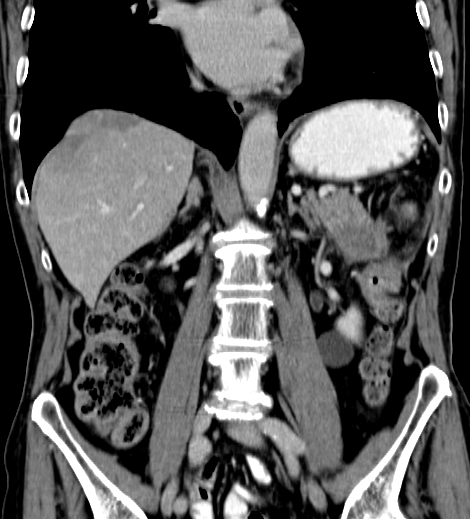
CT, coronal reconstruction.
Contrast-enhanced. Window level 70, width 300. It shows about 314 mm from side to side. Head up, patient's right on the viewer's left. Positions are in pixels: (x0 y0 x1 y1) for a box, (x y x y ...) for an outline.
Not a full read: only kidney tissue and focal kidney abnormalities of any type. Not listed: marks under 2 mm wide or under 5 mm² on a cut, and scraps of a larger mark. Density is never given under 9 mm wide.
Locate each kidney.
The right kidney is not seen on this cut. Left kidney tissue: outline (352 307 358 307 362 315 362 336 359 341 356 342 353 345 350 345 342 336 331 331 336 324 337 320 342 313).
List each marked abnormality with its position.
The left kidney has a focal abnormality of 27 x 22 mm, lower pole, at (315 331 355 369); about 10 HU inside, near water density, lower than the kidney tissue beside it (about 110 HU).